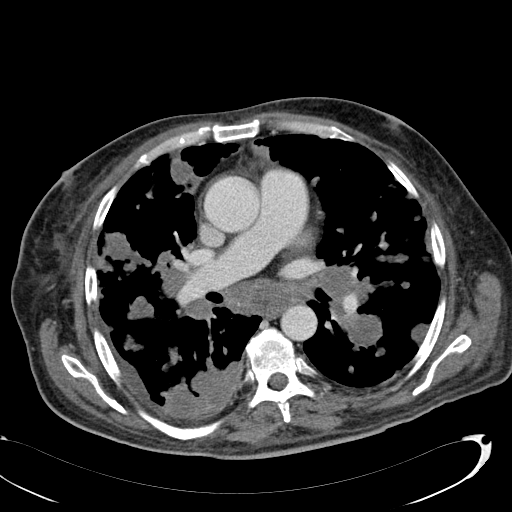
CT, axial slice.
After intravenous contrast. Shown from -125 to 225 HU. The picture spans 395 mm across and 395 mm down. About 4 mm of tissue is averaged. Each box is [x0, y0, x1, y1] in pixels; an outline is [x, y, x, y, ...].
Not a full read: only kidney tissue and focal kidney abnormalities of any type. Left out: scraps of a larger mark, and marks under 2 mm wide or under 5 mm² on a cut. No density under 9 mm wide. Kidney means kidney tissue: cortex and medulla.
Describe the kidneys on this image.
No kidney is on this slice, which lies about 13 cm above the level of the kidneys.